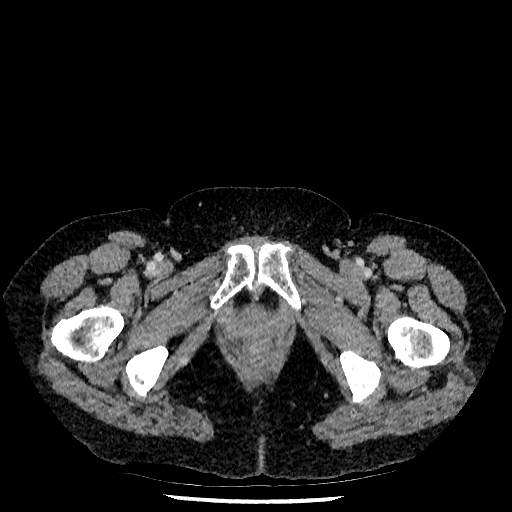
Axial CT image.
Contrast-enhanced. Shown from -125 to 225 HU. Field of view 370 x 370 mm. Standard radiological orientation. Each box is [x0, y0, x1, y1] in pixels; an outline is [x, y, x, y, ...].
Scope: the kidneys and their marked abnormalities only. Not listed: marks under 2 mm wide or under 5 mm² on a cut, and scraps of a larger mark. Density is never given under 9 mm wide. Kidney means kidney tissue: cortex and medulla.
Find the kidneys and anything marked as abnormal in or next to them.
No kidney is on this slice, which lies roughly 18 cm below the level of the kidneys.